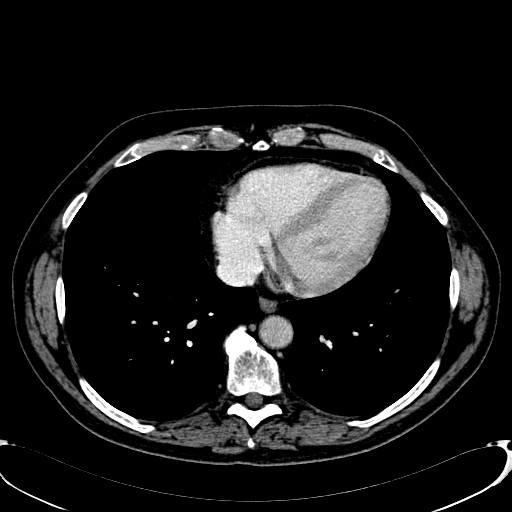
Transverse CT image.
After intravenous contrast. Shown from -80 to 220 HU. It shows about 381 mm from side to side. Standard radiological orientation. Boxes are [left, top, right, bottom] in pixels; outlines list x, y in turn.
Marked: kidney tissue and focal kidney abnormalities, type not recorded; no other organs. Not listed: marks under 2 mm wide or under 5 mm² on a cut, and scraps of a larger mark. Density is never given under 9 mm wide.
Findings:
The slice lies above the level of the kidneys, by about 10 cm; no kidney tissue is cut.